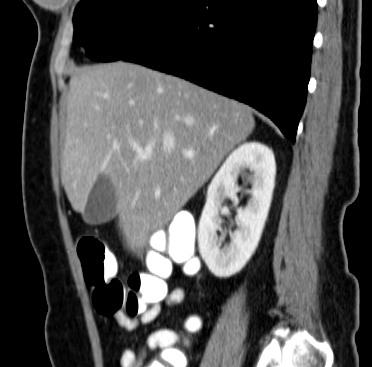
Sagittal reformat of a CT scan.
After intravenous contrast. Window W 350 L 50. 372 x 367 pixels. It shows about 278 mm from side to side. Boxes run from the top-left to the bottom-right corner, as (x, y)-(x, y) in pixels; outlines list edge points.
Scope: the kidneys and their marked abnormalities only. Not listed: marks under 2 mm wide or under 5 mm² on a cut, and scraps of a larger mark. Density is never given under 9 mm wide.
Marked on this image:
The right renal parenchyma is at (195, 139)-(278, 281).
No focal abnormality is marked in the right kidney on this image.